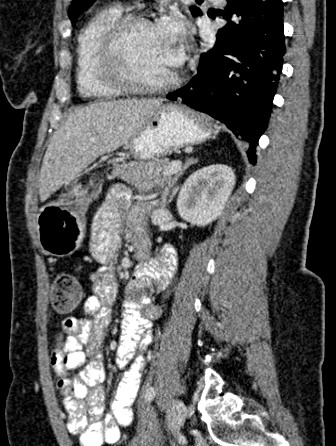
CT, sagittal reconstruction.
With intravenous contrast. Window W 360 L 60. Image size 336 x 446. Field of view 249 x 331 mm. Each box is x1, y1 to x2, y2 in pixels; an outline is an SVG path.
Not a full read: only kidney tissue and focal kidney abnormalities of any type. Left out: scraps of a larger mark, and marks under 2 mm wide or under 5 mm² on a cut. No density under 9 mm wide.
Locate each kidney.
Left kidney tissue: x1=175 y1=162 x2=237 y2=228.
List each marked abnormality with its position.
No focal abnormality is recorded in the left kidney on this cut.